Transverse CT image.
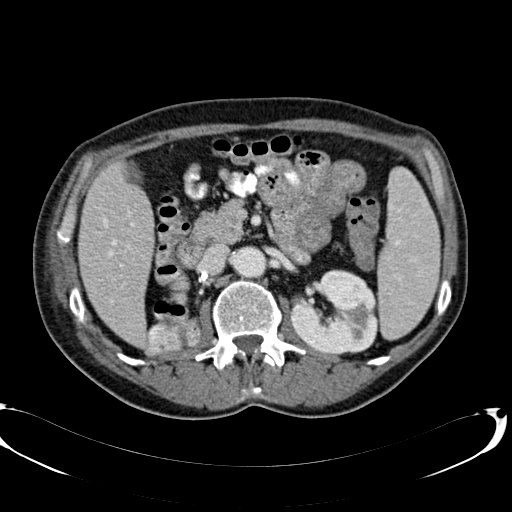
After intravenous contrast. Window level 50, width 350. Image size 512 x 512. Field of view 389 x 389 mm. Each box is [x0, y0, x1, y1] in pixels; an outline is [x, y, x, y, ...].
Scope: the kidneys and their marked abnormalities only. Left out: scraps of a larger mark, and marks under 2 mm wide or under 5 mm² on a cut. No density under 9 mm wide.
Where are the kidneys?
The right kidney is absent. The left renal parenchyma is at [290, 268, 380, 356]; the slice crosses its mid portion.
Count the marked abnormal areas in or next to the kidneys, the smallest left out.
None to list on this cut.